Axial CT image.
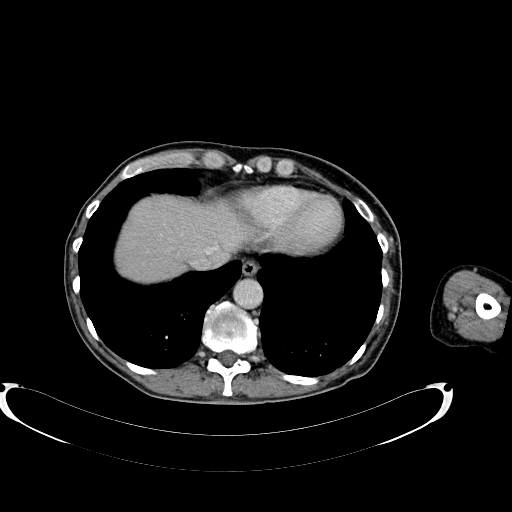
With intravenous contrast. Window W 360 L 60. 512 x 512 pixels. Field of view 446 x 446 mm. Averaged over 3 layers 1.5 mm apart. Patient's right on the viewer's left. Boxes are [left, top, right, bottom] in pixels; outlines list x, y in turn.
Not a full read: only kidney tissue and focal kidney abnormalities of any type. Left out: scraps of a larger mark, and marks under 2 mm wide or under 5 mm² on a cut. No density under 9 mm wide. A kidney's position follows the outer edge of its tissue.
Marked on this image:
This slice is about 4 cm above the level of the kidneys and shows no kidney.